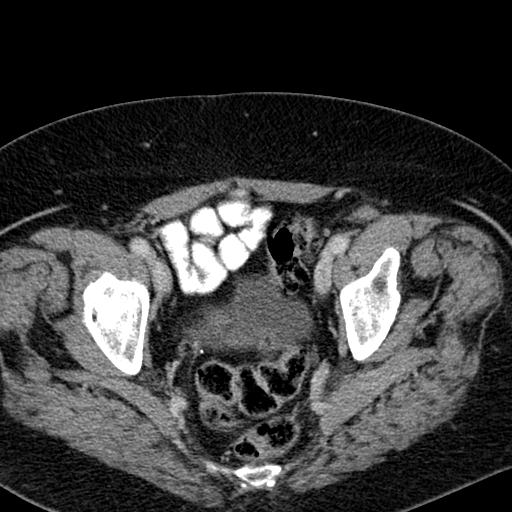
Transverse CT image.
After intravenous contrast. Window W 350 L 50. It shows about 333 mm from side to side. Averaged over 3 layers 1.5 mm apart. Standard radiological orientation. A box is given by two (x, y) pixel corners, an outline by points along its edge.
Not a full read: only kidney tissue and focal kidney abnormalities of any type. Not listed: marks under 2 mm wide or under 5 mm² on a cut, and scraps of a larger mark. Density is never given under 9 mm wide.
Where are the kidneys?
The slice lies below the level of the kidneys, by about 13 cm; no kidney tissue is cut.
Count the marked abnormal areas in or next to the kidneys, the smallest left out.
None.